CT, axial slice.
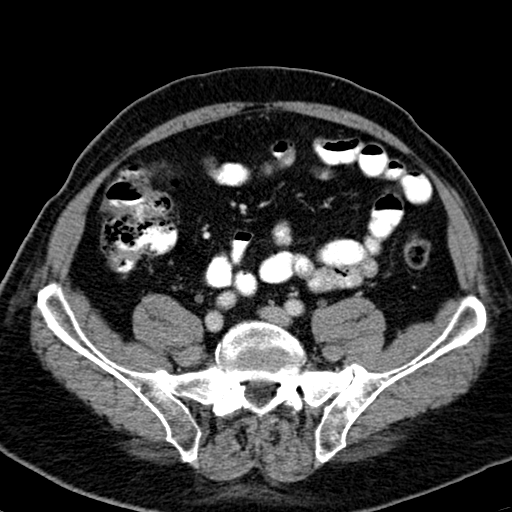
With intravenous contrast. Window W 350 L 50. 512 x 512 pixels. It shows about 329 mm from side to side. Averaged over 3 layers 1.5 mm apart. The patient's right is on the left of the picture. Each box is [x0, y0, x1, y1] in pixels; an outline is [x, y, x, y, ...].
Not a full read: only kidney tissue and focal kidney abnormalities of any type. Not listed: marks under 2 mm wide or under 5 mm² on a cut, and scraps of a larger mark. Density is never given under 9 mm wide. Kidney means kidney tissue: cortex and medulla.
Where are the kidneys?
No kidney is on this slice, which lies roughly 5 cm below the level of the kidneys.
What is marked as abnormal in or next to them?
None.